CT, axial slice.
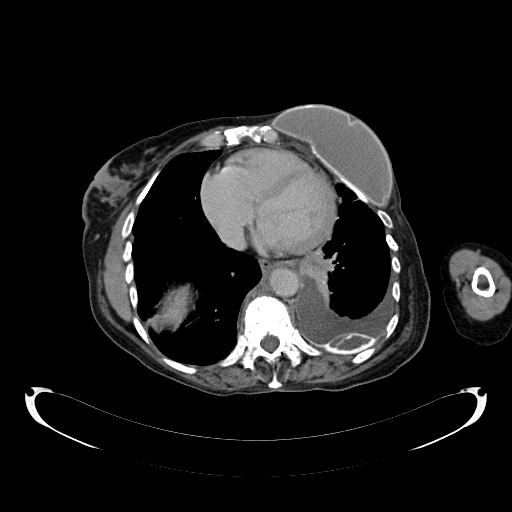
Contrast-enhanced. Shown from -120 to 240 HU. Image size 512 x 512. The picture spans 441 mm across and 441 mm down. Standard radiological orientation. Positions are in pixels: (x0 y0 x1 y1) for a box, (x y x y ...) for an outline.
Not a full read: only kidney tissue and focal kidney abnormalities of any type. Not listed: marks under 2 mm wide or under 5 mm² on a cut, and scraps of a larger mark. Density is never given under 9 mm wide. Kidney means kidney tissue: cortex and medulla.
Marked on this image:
No kidney is on this slice, which lies roughly 5 cm above the level of the kidneys.